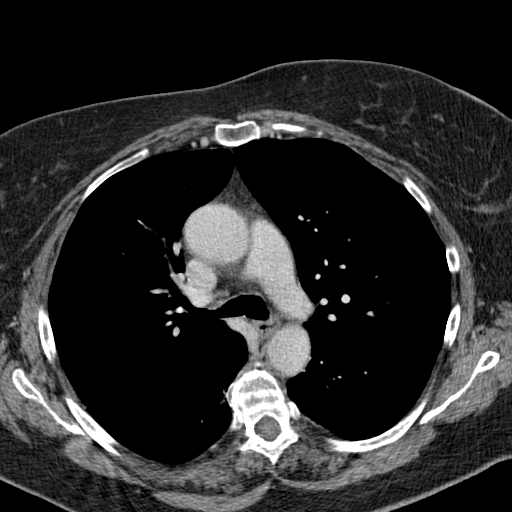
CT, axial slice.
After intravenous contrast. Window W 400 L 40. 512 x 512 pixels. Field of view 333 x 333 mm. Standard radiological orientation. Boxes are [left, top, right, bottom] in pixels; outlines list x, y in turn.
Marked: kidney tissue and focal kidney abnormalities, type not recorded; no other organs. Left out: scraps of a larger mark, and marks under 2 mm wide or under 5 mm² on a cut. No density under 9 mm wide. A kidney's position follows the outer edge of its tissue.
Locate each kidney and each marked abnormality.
No kidney is on this slice, which lies roughly 16 cm above the level of the kidneys.